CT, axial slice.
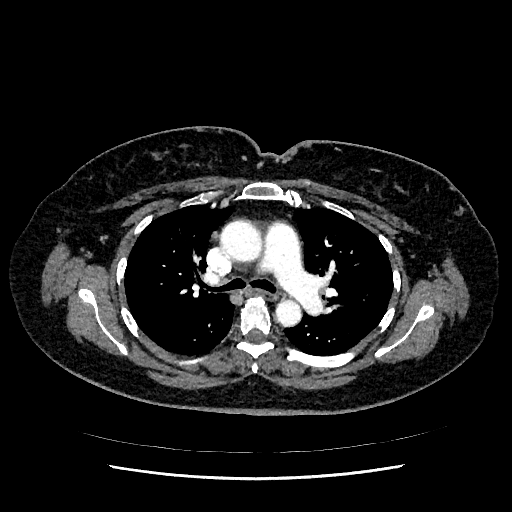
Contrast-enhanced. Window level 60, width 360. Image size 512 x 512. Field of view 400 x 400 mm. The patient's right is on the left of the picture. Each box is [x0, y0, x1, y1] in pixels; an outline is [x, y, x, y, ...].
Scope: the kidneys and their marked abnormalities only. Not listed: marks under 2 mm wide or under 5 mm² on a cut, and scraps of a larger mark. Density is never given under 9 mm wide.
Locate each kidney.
This slice is about 15 cm above the level of the kidneys and shows no kidney.
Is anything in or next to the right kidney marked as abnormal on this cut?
No.
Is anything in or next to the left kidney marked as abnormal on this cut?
No.